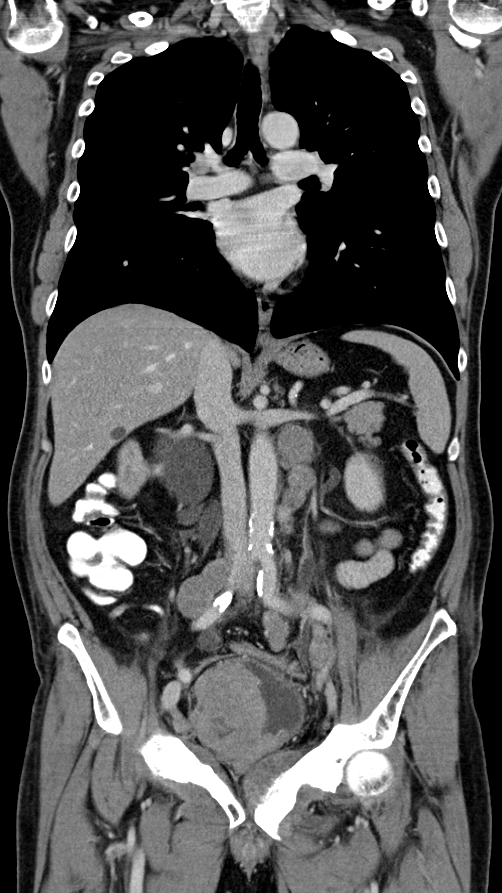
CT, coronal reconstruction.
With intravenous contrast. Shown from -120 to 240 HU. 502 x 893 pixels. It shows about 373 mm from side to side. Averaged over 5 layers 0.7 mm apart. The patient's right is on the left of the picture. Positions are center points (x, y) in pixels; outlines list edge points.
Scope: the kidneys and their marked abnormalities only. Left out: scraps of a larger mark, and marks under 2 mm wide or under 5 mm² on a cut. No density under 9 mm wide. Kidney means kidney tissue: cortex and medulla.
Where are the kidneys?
Right kidney tissue: outline (129, 440) (135, 440) (140, 446) (144, 468) (146, 471) (146, 478) (140, 489) (133, 496) (127, 497) (123, 494) (121, 488) (121, 479) (118, 474) (118, 457) (120, 449). Left kidney tissue: outline (356, 454) (362, 454) (370, 459) (377, 468) (382, 479) (383, 501) (381, 505) (376, 510) (373, 511) (363, 511) (358, 509) (347, 496) (344, 474) (348, 461).
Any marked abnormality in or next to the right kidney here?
No. No focal lesion is recorded in the right kidney on this cut.
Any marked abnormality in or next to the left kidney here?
No. The left kidney shows no marked focal lesion here.